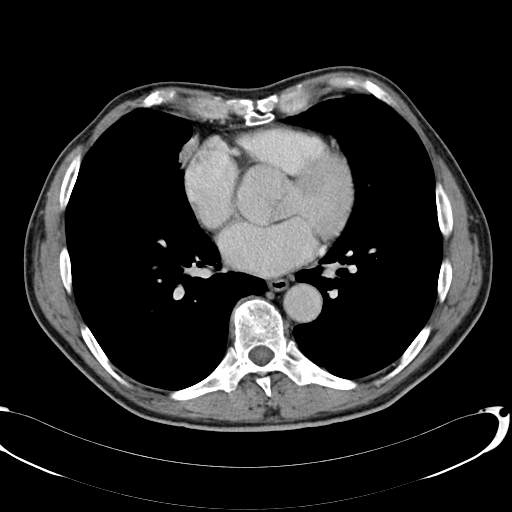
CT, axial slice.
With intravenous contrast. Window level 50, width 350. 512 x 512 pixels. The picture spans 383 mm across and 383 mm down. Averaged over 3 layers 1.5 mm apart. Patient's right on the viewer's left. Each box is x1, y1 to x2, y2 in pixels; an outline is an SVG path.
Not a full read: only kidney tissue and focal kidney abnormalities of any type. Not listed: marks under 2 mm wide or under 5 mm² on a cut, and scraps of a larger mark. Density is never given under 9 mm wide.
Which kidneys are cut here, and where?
No kidney is on this slice, which lies roughly 12 cm above the level of the kidneys.
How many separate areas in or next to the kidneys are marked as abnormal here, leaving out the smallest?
None.